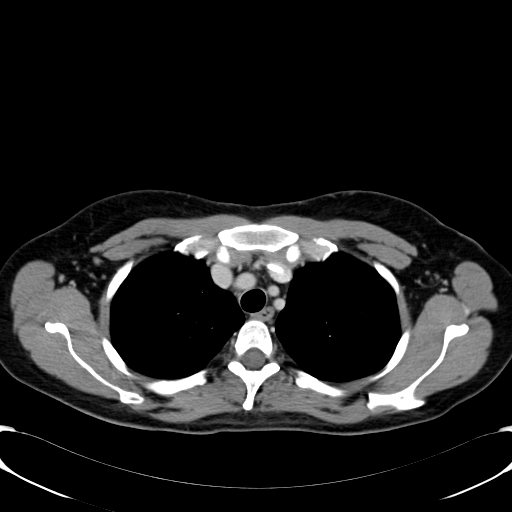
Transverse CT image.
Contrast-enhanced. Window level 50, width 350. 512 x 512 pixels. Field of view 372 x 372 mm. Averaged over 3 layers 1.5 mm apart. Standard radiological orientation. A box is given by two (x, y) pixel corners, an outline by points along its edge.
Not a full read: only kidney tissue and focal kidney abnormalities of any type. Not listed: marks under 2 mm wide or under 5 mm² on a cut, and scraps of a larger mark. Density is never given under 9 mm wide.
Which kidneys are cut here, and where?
No kidney is on this slice, which lies about 18 cm above the level of the kidneys.
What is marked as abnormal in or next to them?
None.